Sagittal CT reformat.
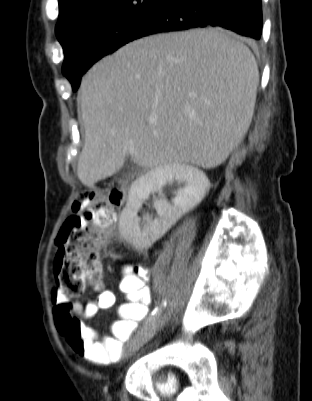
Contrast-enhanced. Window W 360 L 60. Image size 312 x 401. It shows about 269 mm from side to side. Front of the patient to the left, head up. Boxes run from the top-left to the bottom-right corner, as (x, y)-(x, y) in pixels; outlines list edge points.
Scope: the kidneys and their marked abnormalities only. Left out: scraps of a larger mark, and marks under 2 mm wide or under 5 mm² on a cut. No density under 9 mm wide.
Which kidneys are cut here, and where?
The right renal parenchyma is at (116, 161)-(213, 253).
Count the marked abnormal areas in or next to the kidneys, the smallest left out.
None.
No focal lesion is recorded in the right kidney on this cut.